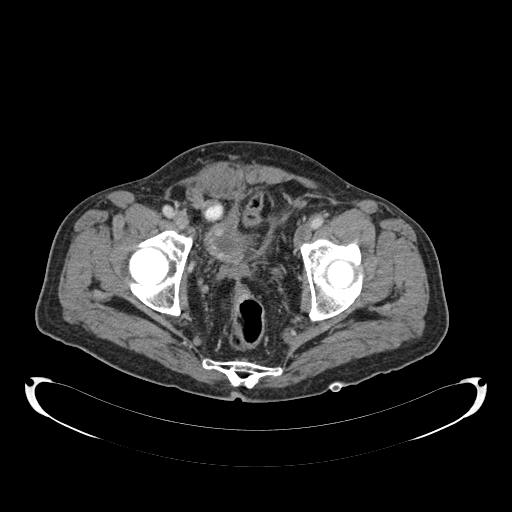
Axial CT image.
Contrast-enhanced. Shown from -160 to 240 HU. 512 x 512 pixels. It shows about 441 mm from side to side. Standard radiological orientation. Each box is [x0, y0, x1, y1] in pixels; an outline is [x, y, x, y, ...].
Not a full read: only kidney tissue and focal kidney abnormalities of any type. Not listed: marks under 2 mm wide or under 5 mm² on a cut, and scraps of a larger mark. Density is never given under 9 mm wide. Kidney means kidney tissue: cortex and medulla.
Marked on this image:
No kidney is on this slice, which lies roughly 10 cm below the level of the kidneys.